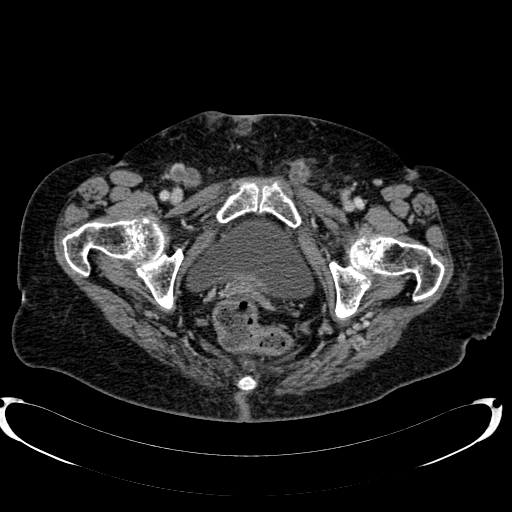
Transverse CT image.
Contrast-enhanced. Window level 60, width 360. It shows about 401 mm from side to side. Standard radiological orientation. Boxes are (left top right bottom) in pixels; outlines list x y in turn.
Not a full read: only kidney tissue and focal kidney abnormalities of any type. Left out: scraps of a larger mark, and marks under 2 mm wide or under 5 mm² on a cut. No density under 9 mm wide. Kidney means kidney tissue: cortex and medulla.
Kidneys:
The slice lies below the level of the kidneys, by roughly 15 cm; no kidney tissue is cut.